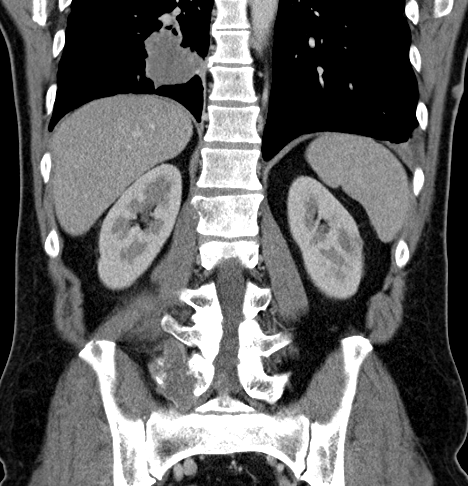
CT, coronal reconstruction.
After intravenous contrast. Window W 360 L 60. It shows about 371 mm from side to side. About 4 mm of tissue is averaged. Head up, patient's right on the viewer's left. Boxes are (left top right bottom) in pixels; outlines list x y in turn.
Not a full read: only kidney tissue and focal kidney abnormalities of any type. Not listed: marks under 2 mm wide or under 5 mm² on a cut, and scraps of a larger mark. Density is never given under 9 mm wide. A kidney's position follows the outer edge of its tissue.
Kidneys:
Right kidney (95 162 184 291). Left kidney (286 174 365 301).